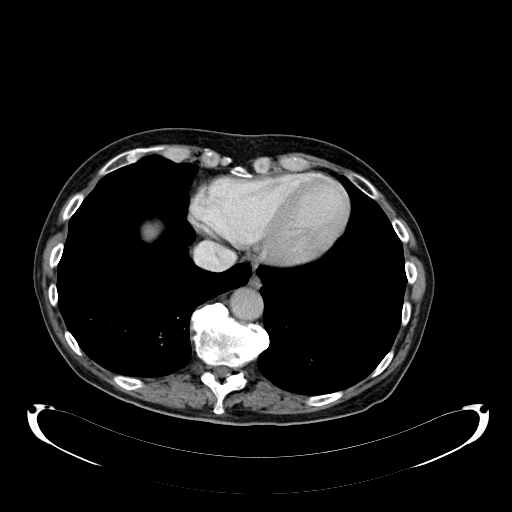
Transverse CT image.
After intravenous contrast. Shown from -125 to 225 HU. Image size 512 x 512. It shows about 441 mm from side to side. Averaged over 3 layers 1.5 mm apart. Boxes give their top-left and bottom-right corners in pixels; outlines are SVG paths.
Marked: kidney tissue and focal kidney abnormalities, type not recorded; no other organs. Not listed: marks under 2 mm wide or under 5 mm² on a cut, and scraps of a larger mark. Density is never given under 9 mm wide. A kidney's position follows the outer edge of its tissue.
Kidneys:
No kidney is on this slice, which lies about 4 cm above the level of the kidneys.